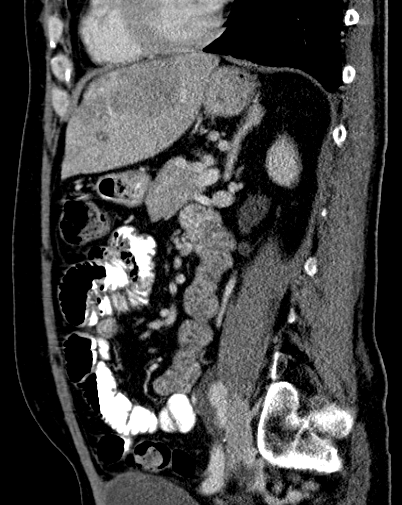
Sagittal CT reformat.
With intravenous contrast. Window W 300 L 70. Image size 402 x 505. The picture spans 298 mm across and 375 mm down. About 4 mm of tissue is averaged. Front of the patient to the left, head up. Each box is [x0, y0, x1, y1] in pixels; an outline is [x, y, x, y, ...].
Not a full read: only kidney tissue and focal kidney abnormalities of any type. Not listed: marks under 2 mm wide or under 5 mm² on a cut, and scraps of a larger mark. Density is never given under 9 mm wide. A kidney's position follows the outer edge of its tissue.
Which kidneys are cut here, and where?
Left kidney [264, 135, 303, 188].
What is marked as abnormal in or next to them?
The left kidney shows no marked focal lesion here.